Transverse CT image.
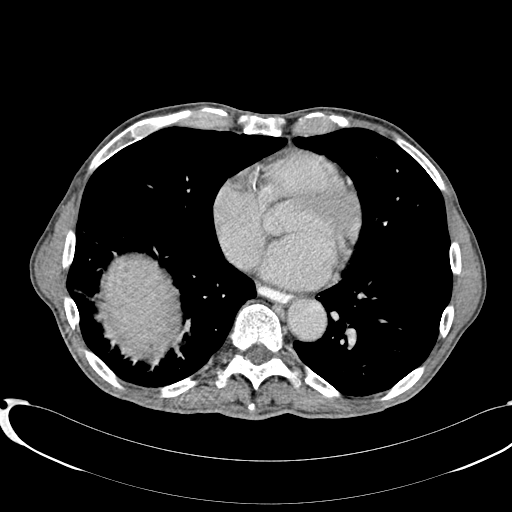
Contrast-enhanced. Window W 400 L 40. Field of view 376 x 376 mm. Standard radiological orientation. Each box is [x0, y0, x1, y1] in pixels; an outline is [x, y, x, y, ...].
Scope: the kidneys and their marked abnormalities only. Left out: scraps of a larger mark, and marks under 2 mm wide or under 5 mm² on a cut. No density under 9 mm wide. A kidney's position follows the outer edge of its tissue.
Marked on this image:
The slice lies above the level of the kidneys, by about 7 cm; no kidney tissue is cut.